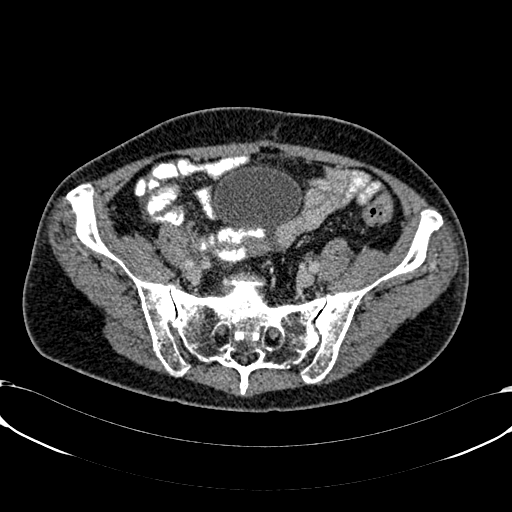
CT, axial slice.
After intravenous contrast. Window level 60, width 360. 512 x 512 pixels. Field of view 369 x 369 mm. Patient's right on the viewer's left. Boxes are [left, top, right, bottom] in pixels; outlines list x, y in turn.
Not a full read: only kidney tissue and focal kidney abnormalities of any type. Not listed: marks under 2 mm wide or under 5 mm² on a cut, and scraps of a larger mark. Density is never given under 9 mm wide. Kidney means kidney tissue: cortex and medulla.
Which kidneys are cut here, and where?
The slice lies below the level of the kidneys, by roughly 8 cm; no kidney tissue is cut.
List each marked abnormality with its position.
None.